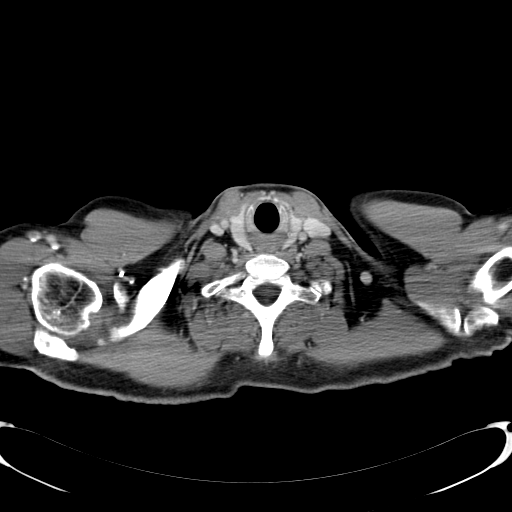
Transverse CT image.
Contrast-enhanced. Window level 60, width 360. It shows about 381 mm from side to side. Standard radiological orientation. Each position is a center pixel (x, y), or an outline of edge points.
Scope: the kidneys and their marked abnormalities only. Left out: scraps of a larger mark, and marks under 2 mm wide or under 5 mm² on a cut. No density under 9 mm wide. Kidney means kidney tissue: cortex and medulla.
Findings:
The slice lies above the level of the kidneys, by roughly 29 cm; no kidney tissue is cut.